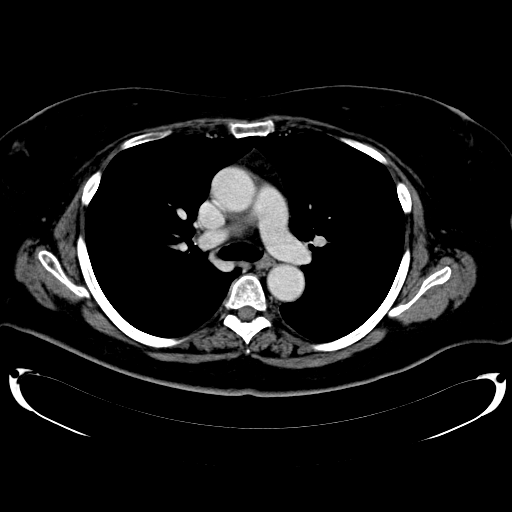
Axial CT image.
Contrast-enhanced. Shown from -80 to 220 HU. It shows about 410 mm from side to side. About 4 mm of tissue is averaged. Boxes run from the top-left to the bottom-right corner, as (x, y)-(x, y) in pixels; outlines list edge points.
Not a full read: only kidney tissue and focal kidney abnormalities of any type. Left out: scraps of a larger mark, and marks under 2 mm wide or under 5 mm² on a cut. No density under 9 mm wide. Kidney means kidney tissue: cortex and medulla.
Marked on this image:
No kidney is on this slice, which lies roughly 21 cm above the level of the kidney.